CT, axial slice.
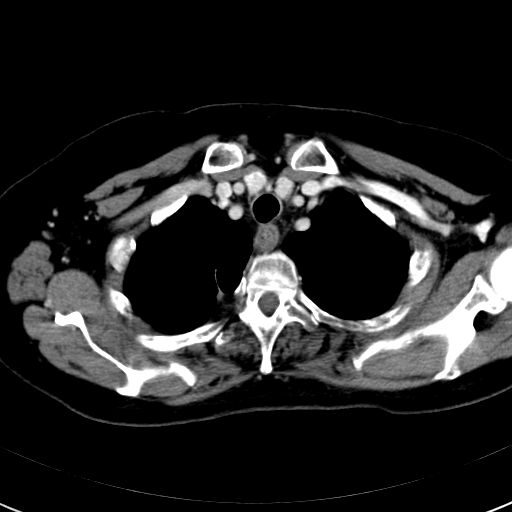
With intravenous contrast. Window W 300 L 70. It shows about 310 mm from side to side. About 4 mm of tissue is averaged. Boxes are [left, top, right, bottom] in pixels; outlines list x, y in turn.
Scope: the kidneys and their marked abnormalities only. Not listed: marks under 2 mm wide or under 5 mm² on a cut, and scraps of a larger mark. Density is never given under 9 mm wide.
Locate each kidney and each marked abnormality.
This slice is roughly 22 cm above the level of the kidneys and shows no kidney.